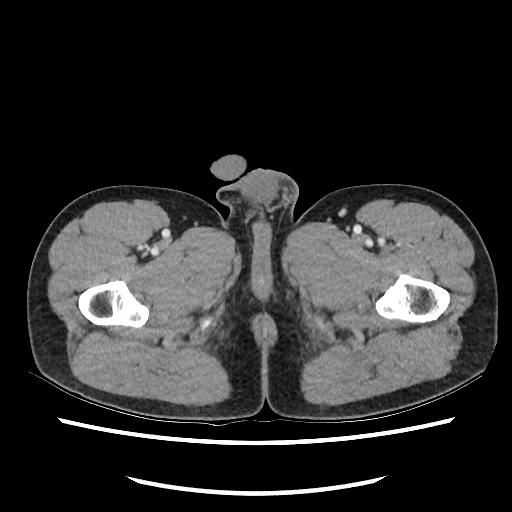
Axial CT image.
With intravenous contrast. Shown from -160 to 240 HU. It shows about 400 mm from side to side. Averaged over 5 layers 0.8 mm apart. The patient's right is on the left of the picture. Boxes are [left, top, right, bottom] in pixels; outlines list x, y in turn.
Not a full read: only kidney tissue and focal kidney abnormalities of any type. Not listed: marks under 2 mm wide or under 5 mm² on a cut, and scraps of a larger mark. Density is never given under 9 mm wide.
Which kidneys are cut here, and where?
The slice lies below the level of the kidneys, by about 25 cm; no kidney tissue is cut.
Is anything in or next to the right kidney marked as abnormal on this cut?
No.
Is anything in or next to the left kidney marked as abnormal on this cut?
No.